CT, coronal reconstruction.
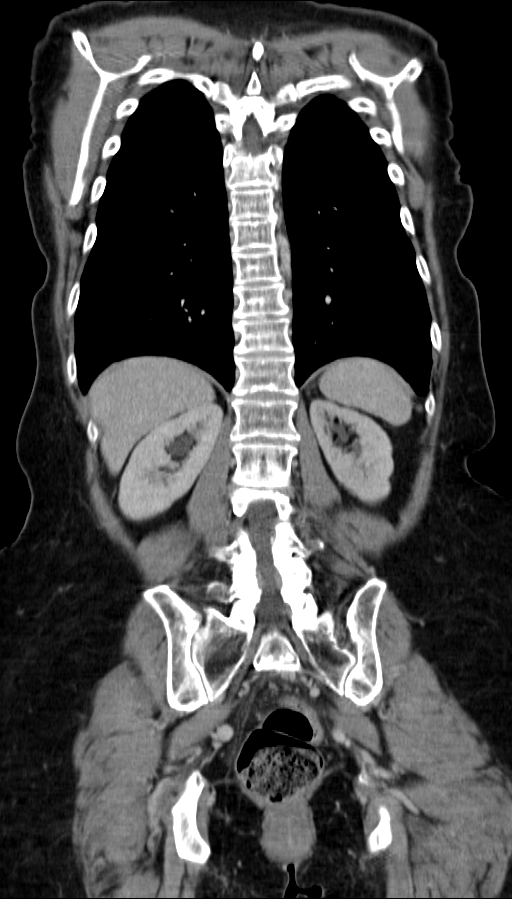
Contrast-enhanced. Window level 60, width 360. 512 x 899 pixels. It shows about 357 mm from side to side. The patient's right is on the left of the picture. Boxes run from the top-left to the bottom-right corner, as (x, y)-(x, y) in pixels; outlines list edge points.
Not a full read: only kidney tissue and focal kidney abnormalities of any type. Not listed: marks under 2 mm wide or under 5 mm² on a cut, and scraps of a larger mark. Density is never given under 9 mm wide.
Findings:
Right kidney tissue: outline (209, 402) (214, 402) (221, 407) (222, 419) (217, 438) (212, 447) (208, 461) (195, 478) (190, 488) (180, 499) (175, 501) (166, 510) (159, 514) (144, 519) (132, 519) (128, 517) (122, 511) (119, 505) (120, 482) (123, 472) (126, 469) (129, 460) (132, 457) (132, 454) (138, 445) (157, 426) (176, 418) (190, 409) (205, 407) (208, 405) (207, 403). Left kidney tissue: outline (318, 398) (328, 400) (340, 407) (346, 407) (354, 411) (358, 411) (362, 415) (365, 415) (377, 424) (379, 424) (389, 438) (392, 446) (393, 471) (389, 481) (389, 493) (385, 498) (379, 502) (363, 501) (354, 493) (352, 493) (334, 475) (318, 443) (316, 433) (311, 423) (310, 406) (311, 403).
No focal abnormality is marked in either kidney on this image.